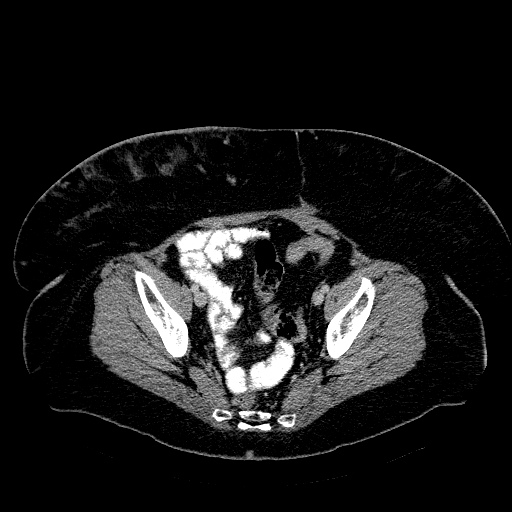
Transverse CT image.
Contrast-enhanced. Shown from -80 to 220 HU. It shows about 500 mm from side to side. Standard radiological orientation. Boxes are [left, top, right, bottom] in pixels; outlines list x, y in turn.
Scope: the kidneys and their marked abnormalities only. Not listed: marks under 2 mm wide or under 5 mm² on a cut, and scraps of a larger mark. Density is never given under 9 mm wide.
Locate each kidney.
This slice is about 15 cm below the level of the kidneys and shows no kidney.
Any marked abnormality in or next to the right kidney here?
No.
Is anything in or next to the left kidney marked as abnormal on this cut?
No.